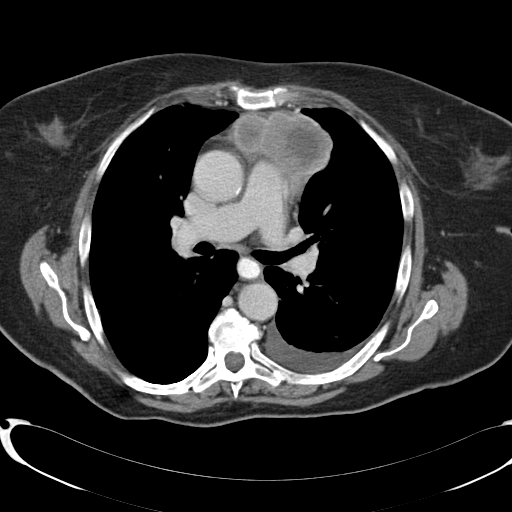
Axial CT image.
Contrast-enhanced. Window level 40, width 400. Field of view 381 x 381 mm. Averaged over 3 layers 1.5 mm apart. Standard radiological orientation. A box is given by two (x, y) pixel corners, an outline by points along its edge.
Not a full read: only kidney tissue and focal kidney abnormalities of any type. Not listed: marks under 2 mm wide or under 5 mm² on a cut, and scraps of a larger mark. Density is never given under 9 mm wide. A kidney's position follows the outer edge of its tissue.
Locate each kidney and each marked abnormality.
The slice lies above the level of the kidneys, by roughly 14 cm; no kidney tissue is cut.